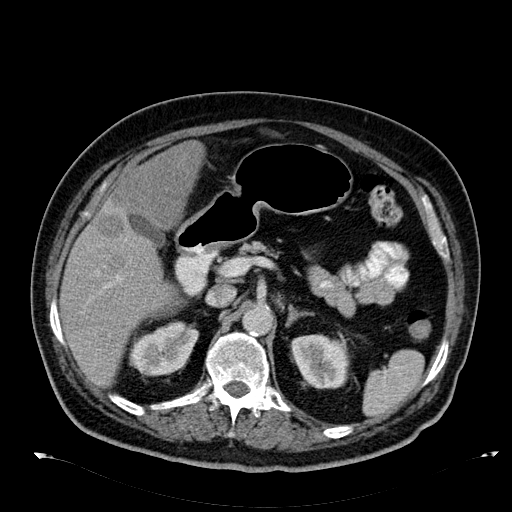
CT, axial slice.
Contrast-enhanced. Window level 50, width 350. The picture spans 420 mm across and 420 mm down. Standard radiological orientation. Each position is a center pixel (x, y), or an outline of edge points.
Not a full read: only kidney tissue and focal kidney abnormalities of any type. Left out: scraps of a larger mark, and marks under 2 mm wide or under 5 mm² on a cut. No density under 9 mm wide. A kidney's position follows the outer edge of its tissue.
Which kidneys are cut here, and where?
Right kidney tissue: outline (180, 322) (198, 331) (198, 339) (193, 348) (193, 351) (191, 352) (187, 363) (182, 368) (167, 374) (150, 375) (147, 370) (143, 370) (140, 372) (136, 367) (133, 366) (130, 362) (130, 355) (132, 354) (134, 344) (141, 336) (154, 333) (157, 329) (166, 327) (167, 325) (172, 323), cut through its upper pole. Left kidney tissue: outline (308, 335) (323, 335) (330, 340) (339, 341) (345, 346) (347, 359) (349, 360) (349, 366) (347, 367) (346, 380) (344, 384) (339, 388) (318, 389) (308, 384) (302, 377) (300, 370) (295, 362) (293, 351) (291, 350) (291, 341) (296, 338) (299, 338) (300, 336), cut through its upper pole.
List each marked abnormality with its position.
Focal lesion of the right kidney, at center (145, 374); seen only at its margin on this cut.